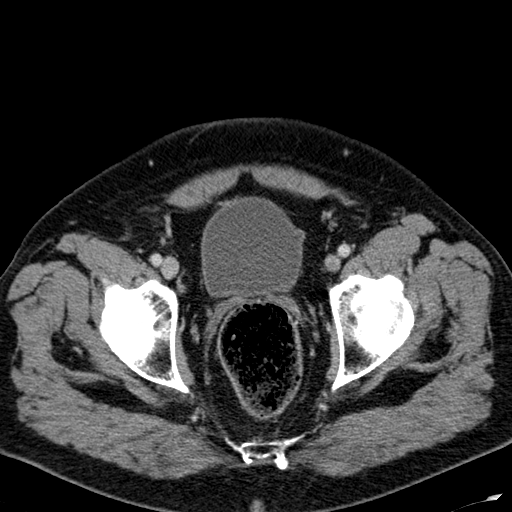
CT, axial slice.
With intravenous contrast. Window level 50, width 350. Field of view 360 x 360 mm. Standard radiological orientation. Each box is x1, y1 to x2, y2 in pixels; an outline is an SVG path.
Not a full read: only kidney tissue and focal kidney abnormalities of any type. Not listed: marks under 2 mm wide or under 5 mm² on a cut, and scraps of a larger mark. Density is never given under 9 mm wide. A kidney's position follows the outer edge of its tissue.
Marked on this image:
This slice is roughly 17 cm below the level of the kidneys and shows no kidney.